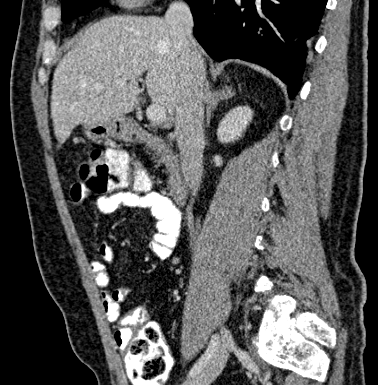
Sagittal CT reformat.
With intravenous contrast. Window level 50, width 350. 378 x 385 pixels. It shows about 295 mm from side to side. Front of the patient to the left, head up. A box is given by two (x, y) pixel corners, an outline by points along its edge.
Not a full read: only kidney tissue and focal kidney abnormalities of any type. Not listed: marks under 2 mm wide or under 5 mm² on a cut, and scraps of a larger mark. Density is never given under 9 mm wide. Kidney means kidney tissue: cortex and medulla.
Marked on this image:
Right kidney tissue: outline (242, 106) (246, 106) (249, 110) (249, 121) (246, 128) (239, 136) (235, 138) (235, 140) (233, 141) (222, 141) (219, 136) (219, 126) (233, 109) (239, 108).
No focal abnormality is recorded in the right kidney on this cut.